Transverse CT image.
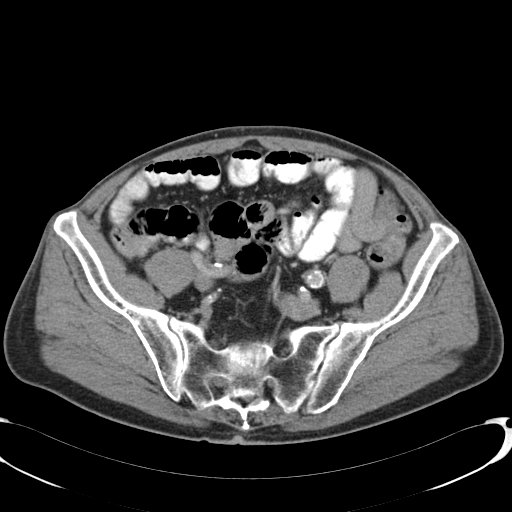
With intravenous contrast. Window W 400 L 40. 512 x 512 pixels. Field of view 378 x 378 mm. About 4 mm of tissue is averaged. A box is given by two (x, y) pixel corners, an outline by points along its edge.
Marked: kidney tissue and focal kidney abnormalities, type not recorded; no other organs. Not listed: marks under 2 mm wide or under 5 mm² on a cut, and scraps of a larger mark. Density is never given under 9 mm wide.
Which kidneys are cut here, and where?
No kidney is on this slice, which lies about 6 cm below the level of the kidneys.
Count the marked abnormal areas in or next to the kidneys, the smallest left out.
None.